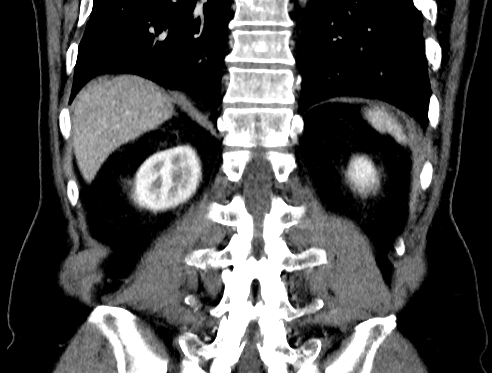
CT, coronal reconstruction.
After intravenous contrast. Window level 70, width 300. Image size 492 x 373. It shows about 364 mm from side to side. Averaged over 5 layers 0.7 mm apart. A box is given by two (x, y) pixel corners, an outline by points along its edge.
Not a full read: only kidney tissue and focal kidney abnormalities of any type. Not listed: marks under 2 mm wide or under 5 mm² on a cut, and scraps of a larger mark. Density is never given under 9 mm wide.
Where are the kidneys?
Right kidney tissue: (132, 145)-(202, 213). The left renal parenchyma is at (345, 155)-(380, 194).
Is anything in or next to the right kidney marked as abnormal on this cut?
No. No focal abnormality is marked in the right kidney on this image.
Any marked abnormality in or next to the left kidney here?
No. No focal lesion is recorded in the left kidney on this cut.